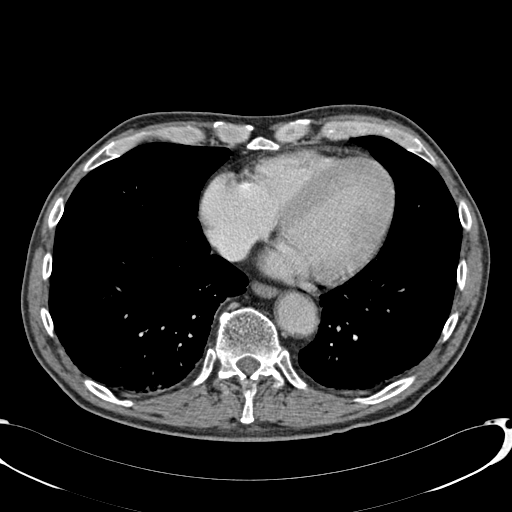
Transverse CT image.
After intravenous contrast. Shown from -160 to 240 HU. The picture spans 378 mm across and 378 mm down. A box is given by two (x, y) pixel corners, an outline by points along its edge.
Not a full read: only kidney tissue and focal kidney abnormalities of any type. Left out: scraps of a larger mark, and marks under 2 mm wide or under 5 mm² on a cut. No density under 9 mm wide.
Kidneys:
No kidney is on this slice, which lies about 9 cm above the level of the kidneys.